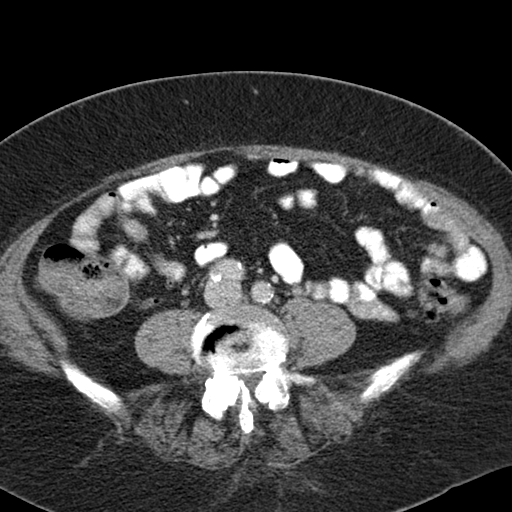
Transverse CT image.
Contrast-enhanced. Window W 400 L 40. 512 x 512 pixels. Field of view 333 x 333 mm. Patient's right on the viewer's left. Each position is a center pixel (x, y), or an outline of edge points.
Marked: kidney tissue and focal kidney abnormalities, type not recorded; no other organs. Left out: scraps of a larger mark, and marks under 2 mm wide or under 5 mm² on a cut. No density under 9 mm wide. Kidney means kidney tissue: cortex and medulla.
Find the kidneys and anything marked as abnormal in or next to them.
This slice is less than 3 cm below the level of the kidneys and shows no kidney.